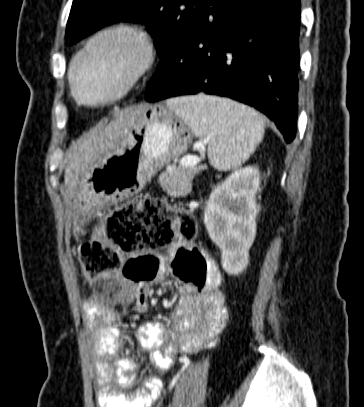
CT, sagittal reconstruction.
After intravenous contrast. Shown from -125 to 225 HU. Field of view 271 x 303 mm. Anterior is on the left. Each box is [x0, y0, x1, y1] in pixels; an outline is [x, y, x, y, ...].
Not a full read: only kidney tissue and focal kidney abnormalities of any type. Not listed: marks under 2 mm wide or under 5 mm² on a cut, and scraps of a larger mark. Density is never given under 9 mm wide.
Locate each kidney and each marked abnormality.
Left kidney tissue: outline [242, 167, 256, 167, 257, 170, 260, 172, 260, 189, 257, 195, 256, 236, 249, 251, 249, 260, 247, 268, 240, 276, 231, 276, 225, 272, 225, 269, 222, 266, 220, 250, 210, 239, 208, 231, 204, 224, 204, 212, 213, 188, 221, 183, 229, 175, 231, 175, 234, 171, 238, 171].
The left kidney shows no marked focal lesion here.